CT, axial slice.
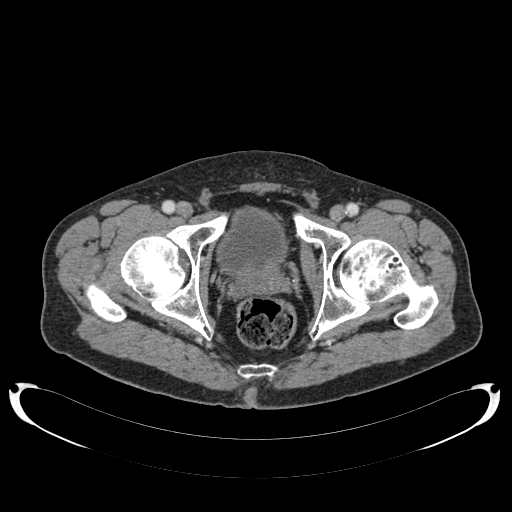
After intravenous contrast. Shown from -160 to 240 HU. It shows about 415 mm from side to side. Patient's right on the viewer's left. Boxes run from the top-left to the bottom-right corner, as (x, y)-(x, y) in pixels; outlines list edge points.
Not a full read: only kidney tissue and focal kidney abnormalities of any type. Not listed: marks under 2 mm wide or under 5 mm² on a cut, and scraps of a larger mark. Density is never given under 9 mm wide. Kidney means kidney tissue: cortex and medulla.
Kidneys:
No kidney is on this slice, which lies roughly 18 cm below the level of the kidneys.